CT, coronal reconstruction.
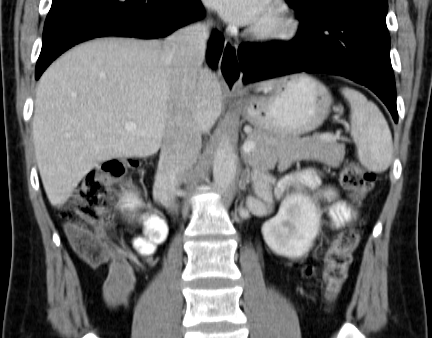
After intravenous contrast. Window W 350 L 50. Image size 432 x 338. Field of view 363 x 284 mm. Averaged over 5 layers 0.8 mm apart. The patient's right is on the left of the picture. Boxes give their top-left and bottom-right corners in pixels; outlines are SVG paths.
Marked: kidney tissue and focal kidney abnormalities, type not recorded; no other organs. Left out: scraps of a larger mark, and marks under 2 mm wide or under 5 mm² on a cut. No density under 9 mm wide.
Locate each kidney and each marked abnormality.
Right kidney tissue: x1=119 y1=188 x2=142 y2=215. Left kidney tissue: x1=261 y1=192 x2=322 y2=261.
No focal abnormality is marked in either kidney on this image.